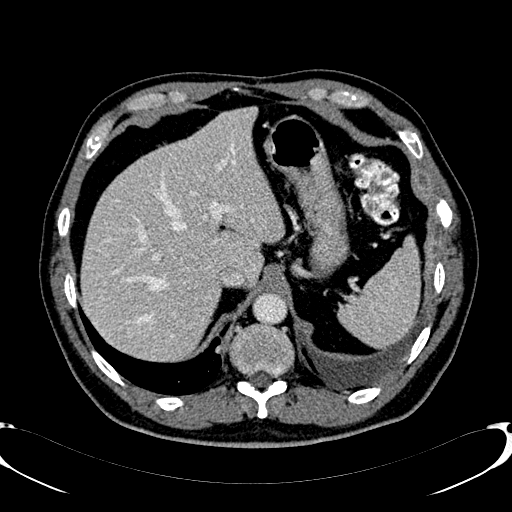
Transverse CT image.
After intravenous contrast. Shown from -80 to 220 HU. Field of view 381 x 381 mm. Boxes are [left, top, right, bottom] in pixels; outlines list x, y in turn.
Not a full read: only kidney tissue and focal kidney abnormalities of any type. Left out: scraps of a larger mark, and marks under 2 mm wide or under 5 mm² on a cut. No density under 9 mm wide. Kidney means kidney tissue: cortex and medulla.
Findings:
No kidney is on this slice, which lies roughly 4 cm above the level of the kidneys.